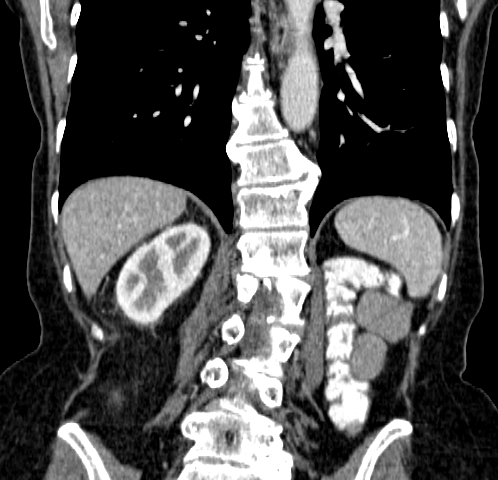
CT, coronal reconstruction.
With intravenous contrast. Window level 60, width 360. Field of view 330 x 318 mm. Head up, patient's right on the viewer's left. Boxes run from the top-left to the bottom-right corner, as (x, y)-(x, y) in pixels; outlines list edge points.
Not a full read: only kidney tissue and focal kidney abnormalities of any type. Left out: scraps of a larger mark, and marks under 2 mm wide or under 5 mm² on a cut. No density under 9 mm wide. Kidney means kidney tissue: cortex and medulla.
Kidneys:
Right kidney tissue: outline (187, 222) (195, 222) (208, 232) (210, 247) (208, 250) (206, 261) (199, 276) (194, 283) (187, 289) (186, 292) (183, 292) (166, 307) (160, 317) (146, 324) (138, 324) (136, 322) (133, 322) (123, 312) (121, 308) (118, 297) (118, 291) (116, 287) (124, 263) (141, 245) (149, 245) (160, 233) (172, 227) (176, 227) (180, 224) (185, 224). The left kidney is not seen on this cut.
- 7 by 3 mm focal abnormality of the right kidney, lateral upper third, at (141, 239)-(154, 246).